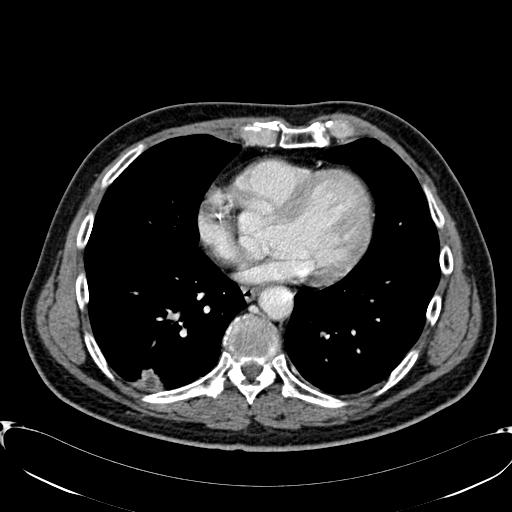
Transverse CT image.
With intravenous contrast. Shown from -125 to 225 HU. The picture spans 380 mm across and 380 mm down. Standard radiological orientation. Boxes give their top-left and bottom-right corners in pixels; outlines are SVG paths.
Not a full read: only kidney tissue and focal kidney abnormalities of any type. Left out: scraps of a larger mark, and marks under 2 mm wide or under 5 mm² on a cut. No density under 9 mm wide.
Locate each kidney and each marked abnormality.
No kidney is on this slice, which lies about 9 cm above the level of the kidney.